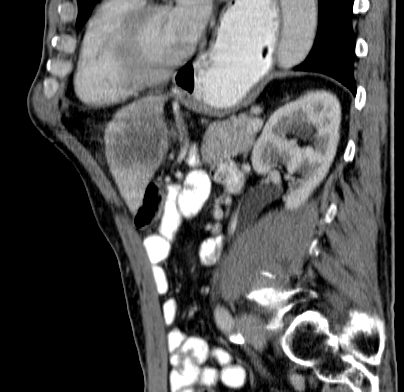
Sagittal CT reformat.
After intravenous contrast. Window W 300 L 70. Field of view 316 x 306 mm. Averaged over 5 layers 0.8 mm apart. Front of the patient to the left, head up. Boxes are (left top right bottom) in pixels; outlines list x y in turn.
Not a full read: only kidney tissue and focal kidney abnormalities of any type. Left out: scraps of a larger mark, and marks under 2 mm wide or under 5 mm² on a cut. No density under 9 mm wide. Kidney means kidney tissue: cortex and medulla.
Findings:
The left renal parenchyma is at (250 89 343 211).
The left kidney shows no marked lesion here.